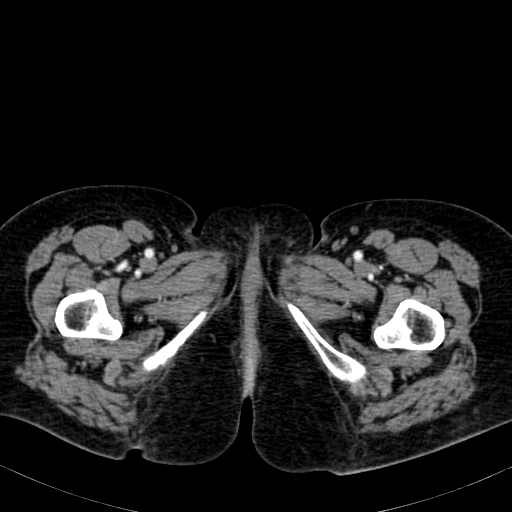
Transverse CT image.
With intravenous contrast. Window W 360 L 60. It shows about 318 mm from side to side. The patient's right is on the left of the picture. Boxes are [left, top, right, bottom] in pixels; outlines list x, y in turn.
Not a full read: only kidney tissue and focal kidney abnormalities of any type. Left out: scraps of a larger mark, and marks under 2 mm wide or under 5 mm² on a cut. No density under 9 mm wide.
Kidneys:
This slice is roughly 24 cm below the level of the kidneys and shows no kidney.